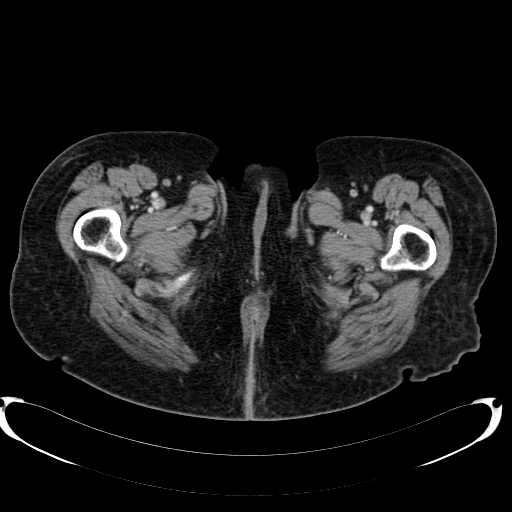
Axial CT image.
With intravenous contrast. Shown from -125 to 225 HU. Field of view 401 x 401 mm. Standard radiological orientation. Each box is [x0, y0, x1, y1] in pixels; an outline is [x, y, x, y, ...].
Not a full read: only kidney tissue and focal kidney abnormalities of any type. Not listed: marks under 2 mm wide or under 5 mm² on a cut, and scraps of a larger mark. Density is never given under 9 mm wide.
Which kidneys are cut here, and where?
The slice lies below the level of the kidneys, by about 21 cm; no kidney tissue is cut.
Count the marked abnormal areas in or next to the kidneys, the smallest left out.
None.